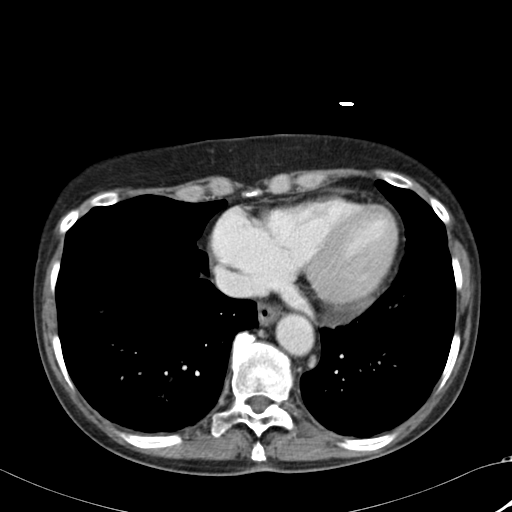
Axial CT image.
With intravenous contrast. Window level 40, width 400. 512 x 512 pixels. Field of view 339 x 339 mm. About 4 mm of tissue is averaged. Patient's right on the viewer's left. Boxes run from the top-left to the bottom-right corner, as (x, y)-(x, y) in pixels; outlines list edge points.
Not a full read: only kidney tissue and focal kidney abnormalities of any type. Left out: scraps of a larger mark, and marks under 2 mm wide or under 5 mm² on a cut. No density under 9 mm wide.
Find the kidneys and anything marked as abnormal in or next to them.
No kidney is on this slice, which lies about 6 cm above the level of the kidney.